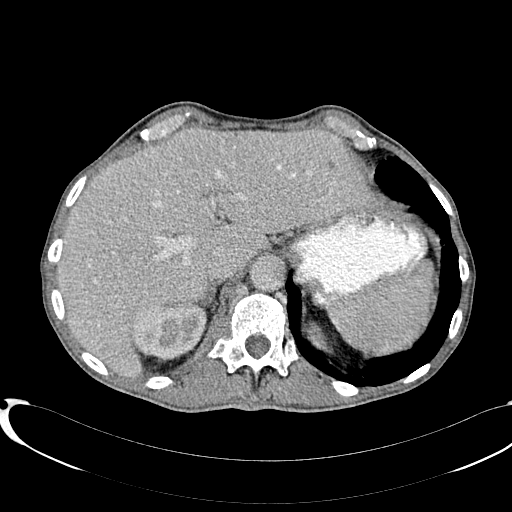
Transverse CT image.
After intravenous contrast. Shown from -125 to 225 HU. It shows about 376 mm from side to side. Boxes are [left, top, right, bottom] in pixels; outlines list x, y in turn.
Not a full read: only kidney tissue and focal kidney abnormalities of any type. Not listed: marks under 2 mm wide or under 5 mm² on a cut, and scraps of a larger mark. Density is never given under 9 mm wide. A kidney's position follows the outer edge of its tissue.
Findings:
Right kidney tissue: outline [182, 301, 192, 302, 194, 305, 199, 306, 201, 309, 203, 309, 204, 313, 206, 314, 206, 324, 204, 327, 204, 331, 200, 339, 197, 341, 196, 345, 187, 353, 178, 355, 177, 357, 172, 359, 167, 359, 166, 361, 162, 361, 156, 355, 142, 352, 137, 346, 135, 338, 132, 334, 133, 322, 139, 315, 139, 313, 142, 312, 144, 309, 149, 308, 150, 306, 169, 309, 175, 308]. Left kidney tissue: outline [310, 322, 315, 323, 320, 328, 321, 331, 323, 332, 325, 341, 328, 344, 326, 350, 321, 350, 314, 345, 309, 339, 308, 337, 308, 328, 307, 327]; the slice crosses its upper pole.
No lesion is recorded in either kidney on this cut.